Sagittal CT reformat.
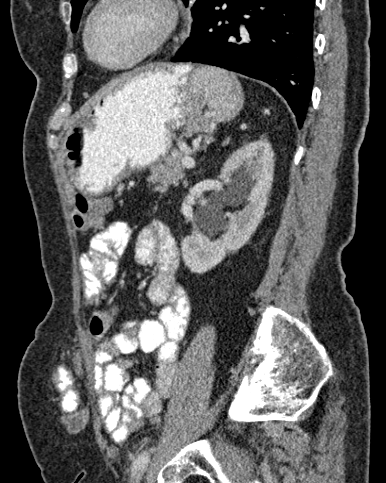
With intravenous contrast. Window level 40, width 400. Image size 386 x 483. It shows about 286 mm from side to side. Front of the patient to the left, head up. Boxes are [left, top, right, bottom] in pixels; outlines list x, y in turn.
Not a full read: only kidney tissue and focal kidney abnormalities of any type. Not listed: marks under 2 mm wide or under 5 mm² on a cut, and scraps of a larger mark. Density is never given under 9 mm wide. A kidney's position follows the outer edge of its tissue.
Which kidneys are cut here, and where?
Left kidney tissue: outline [256, 141, 267, 142, 273, 148, 275, 153, 275, 164, 272, 174, 272, 188, 261, 221, 252, 235, 239, 249, 229, 250, 227, 252, 226, 257, 209, 269, 202, 271, 195, 270, 189, 266, 187, 260, 183, 256, 183, 239, 191, 235, 203, 237, 211, 242, 222, 241, 226, 239, 226, 234, 231, 225, 234, 213, 246, 204, 246, 199, 248, 195, 257, 185, 250, 175, 244, 176, 246, 172, 246, 169, 244, 167, 241, 167, 239, 169, 239, 172, 234, 177, 233, 182, 230, 185, 226, 185, 220, 178, 220, 170, 224, 167, 226, 161, 238, 149].
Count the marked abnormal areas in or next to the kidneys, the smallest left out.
None.
The left kidney shows no marked abnormality here.